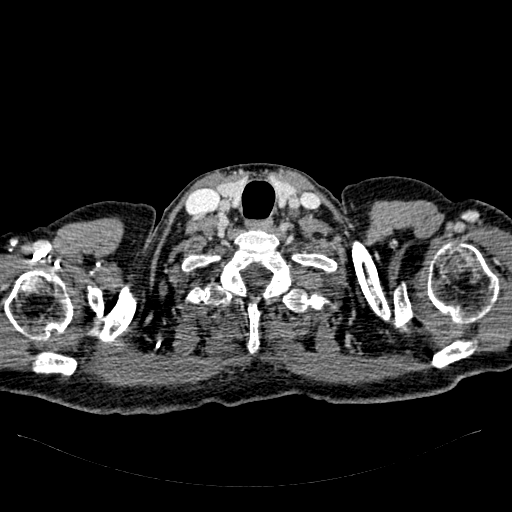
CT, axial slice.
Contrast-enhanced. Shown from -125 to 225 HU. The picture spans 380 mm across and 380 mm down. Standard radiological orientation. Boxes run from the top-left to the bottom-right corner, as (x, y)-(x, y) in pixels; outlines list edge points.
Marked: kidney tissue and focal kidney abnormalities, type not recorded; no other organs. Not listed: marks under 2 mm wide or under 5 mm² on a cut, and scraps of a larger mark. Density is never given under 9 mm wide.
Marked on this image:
No kidney is on this slice, which lies about 27 cm above the level of the kidneys.